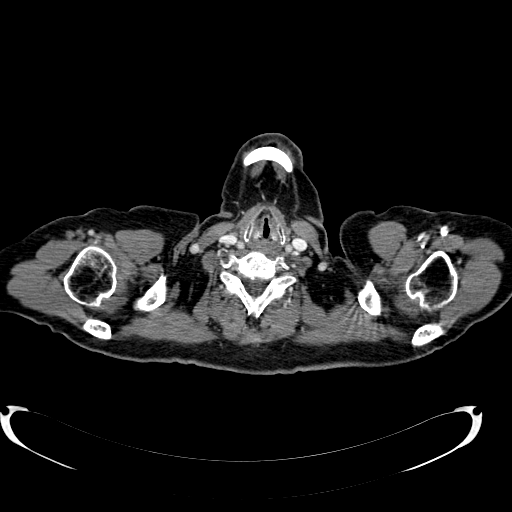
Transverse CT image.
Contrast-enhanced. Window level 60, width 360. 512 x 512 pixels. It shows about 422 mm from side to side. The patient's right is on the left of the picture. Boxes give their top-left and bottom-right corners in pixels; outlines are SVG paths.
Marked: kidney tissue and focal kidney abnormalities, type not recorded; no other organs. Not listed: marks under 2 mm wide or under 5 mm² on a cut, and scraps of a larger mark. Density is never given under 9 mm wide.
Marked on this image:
This slice is roughly 25 cm above the level of the kidneys and shows no kidney.